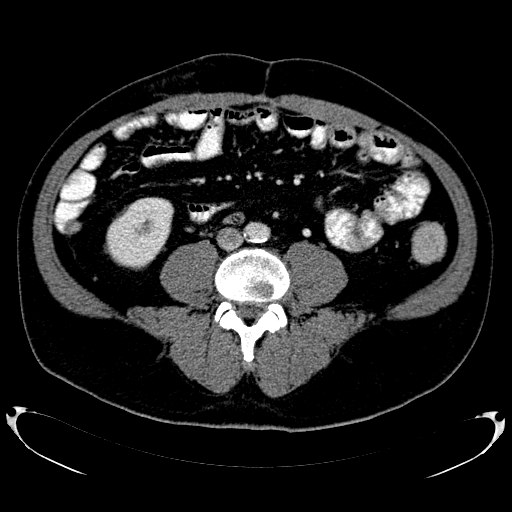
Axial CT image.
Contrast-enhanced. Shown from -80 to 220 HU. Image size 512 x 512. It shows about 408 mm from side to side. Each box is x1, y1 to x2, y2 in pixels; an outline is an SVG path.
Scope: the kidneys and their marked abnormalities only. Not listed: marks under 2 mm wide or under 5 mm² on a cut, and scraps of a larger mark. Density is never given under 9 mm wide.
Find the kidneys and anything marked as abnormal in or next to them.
Right kidney x1=106 y1=196 x2=175 y2=269, cut through its lower pole. The left kidney is not seen on this cut.
No lesion is recorded in the right kidney on this cut.